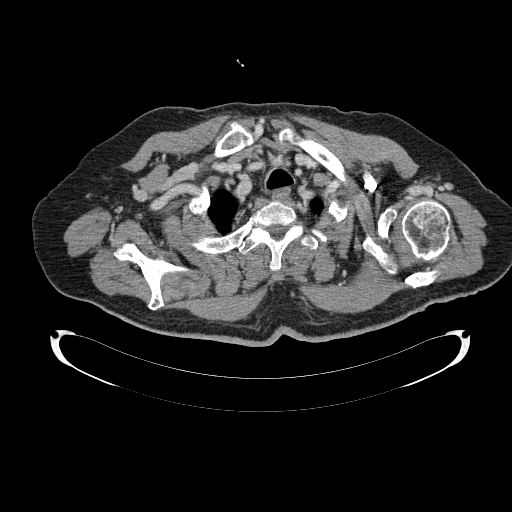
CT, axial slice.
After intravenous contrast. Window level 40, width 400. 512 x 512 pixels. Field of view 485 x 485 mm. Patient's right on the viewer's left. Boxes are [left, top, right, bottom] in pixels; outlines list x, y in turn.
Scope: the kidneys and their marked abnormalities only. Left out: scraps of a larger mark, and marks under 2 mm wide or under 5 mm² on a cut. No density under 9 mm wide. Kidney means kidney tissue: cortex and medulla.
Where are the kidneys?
The slice lies above the level of the kidneys, by roughly 26 cm; no kidney tissue is cut.
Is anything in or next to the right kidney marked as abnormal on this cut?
No.
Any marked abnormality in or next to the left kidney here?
No.